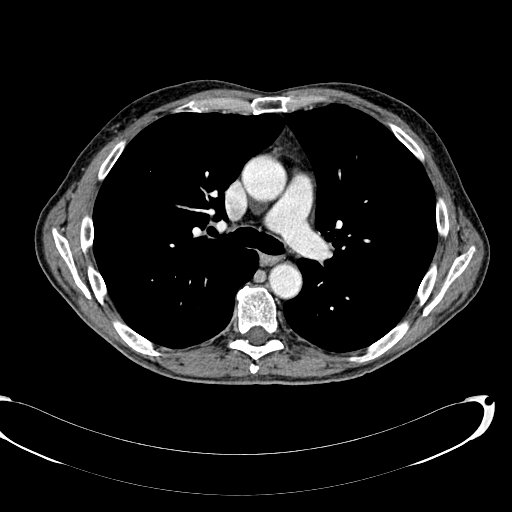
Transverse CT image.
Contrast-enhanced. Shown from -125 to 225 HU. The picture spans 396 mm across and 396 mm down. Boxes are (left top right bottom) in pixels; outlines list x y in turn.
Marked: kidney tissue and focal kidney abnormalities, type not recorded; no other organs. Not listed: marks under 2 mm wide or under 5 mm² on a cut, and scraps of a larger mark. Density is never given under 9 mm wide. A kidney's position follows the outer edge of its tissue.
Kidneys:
The slice lies above the level of the kidney, by about 15 cm; no kidney tissue is cut.